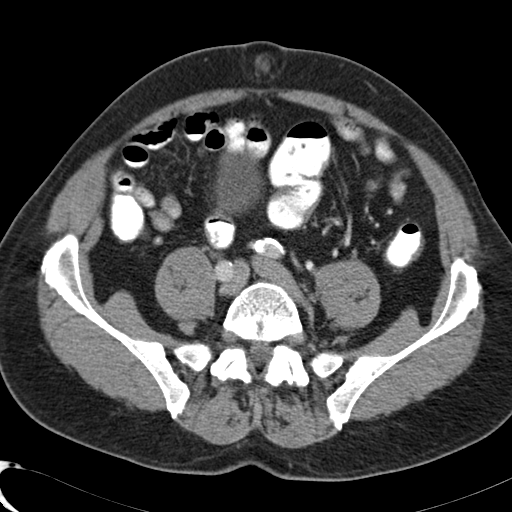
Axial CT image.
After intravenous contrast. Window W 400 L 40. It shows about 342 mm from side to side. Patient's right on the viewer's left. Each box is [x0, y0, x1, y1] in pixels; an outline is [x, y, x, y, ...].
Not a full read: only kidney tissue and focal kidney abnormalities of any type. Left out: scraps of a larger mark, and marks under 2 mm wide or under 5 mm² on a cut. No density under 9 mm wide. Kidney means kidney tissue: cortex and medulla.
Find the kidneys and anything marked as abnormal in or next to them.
This slice is about 4 cm below the level of the kidneys and shows no kidney.